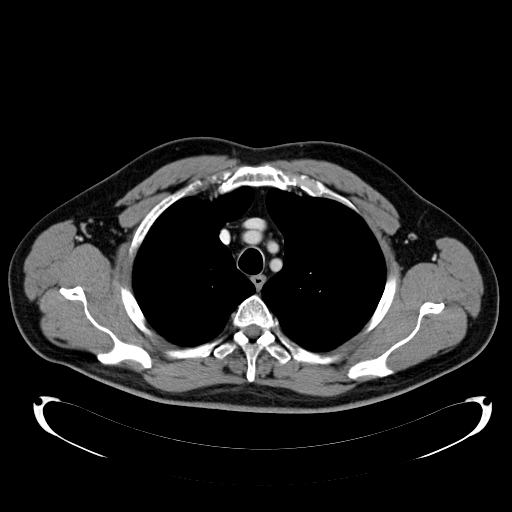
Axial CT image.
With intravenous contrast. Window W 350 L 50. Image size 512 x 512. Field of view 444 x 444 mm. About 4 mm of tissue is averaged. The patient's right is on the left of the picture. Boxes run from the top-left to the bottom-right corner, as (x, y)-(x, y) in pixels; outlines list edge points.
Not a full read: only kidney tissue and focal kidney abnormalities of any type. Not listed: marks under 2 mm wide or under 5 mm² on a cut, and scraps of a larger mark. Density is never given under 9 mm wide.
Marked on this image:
The slice lies above the level of the kidneys, by about 24 cm; no kidney tissue is cut.